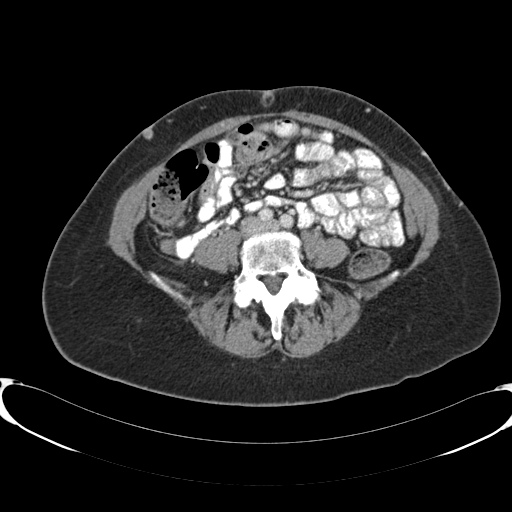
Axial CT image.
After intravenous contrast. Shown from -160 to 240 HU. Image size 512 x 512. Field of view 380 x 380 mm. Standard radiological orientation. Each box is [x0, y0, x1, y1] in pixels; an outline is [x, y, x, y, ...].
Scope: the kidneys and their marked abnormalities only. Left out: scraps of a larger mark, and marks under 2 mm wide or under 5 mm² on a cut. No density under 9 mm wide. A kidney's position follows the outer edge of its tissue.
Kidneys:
This slice is about 3 cm below the level of the kidneys and shows no kidney.